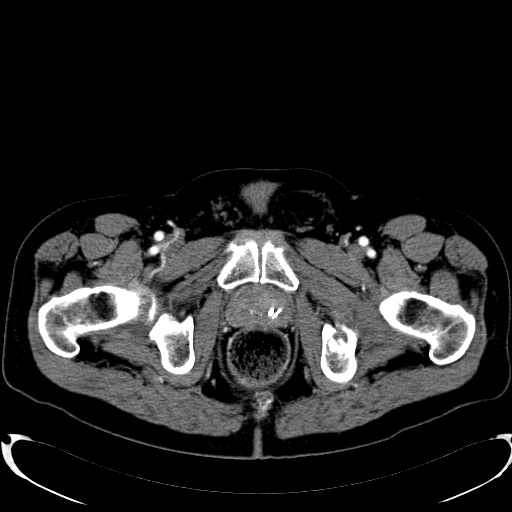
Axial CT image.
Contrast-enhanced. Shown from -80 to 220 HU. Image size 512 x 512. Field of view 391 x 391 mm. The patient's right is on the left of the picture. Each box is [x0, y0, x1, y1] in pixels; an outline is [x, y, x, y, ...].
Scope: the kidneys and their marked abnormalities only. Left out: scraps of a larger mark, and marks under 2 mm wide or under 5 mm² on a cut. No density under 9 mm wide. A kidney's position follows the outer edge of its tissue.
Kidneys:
The slice lies below the level of the kidney, by roughly 19 cm; no kidney tissue is cut.